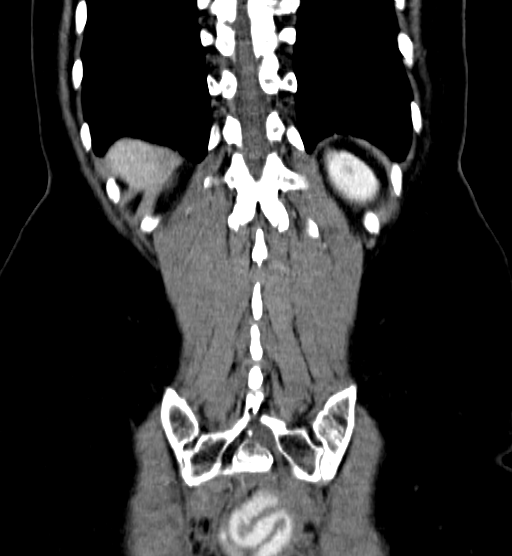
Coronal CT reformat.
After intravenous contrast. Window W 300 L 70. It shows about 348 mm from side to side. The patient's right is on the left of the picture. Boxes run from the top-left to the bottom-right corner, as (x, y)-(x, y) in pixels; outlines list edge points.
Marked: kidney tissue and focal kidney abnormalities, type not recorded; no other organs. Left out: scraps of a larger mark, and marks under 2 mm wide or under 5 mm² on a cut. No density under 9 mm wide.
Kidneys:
The right kidney is not seen on this cut. Left kidney tissue: outline (330, 150) (346, 151) (362, 161) (370, 168) (375, 175) (378, 183) (377, 191) (373, 196) (361, 197) (359, 199) (347, 199) (344, 198) (338, 192) (329, 177) (329, 172) (326, 167) (329, 160) (328, 151).
No focal abnormality is marked in the left kidney on this image.